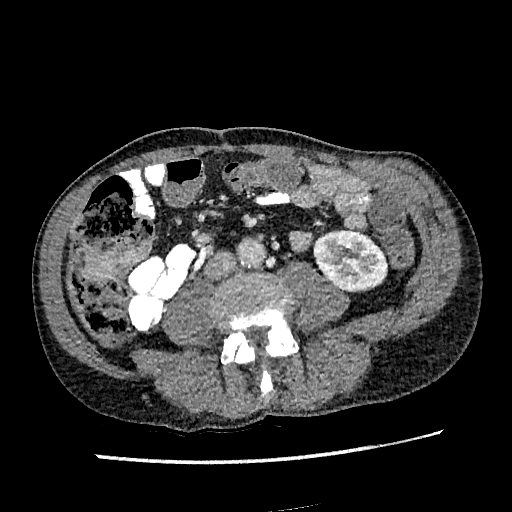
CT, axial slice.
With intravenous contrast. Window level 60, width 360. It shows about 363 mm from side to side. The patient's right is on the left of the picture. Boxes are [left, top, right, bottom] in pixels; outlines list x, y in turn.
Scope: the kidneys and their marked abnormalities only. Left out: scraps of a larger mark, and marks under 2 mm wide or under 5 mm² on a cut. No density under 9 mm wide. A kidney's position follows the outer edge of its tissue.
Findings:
The right kidney is not seen on this cut. The left renal parenchyma is at [312, 229, 390, 294], at the level of its lower third.
No focal abnormality is marked in the left kidney on this image.